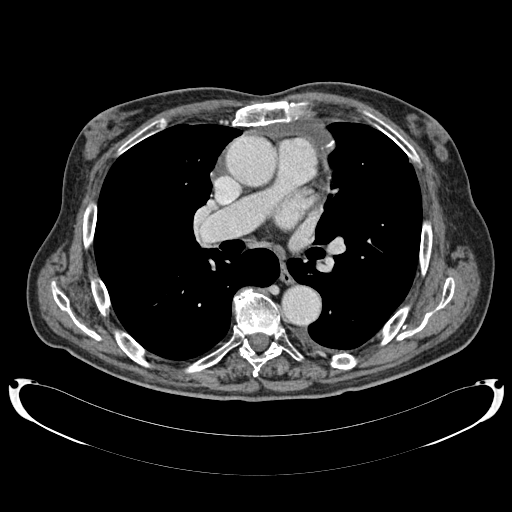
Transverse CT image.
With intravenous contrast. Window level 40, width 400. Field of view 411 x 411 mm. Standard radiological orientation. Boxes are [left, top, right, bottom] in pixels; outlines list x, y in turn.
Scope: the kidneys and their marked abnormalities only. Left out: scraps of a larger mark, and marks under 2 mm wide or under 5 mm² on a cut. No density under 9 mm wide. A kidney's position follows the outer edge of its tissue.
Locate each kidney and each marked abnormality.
The slice lies above the level of the kidneys, by roughly 14 cm; no kidney tissue is cut.